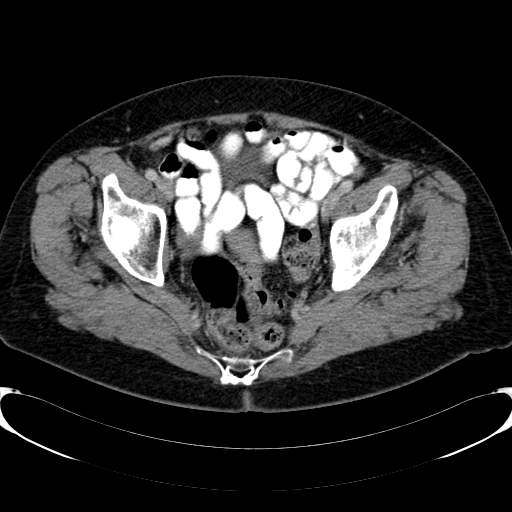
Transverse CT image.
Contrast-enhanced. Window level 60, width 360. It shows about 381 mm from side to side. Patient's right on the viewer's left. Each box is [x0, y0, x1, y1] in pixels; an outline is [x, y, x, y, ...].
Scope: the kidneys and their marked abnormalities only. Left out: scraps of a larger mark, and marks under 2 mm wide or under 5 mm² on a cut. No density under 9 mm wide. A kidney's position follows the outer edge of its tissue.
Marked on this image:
The slice lies below the level of the kidneys, by about 10 cm; no kidney tissue is cut.